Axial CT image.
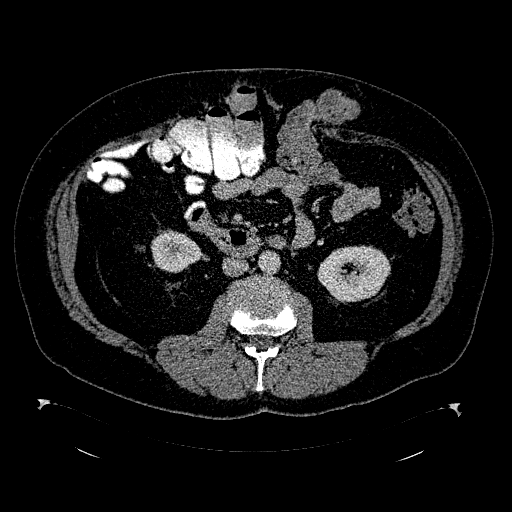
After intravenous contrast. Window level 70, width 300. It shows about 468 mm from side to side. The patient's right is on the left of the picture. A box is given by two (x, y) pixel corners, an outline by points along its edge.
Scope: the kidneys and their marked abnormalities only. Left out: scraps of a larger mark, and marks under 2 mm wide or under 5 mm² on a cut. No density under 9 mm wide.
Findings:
Right kidney (149, 228)-(204, 274), cut through its lower third. The left renal parenchyma is at (317, 244)-(392, 304), cut through its lower third.
No focal abnormality is marked in either kidney on this image.